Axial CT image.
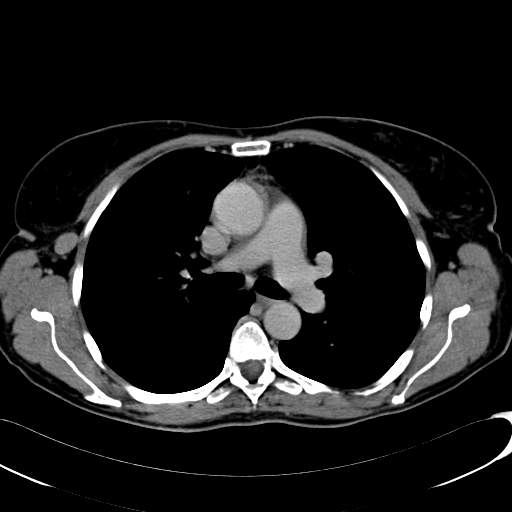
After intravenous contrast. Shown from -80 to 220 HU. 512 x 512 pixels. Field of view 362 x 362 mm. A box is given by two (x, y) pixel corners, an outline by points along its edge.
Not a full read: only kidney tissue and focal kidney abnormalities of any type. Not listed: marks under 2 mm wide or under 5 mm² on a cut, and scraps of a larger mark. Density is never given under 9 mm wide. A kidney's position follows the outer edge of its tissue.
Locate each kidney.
No kidney is on this slice, which lies roughly 13 cm above the level of the kidneys.
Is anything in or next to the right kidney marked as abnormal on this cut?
No.
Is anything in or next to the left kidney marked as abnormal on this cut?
No.